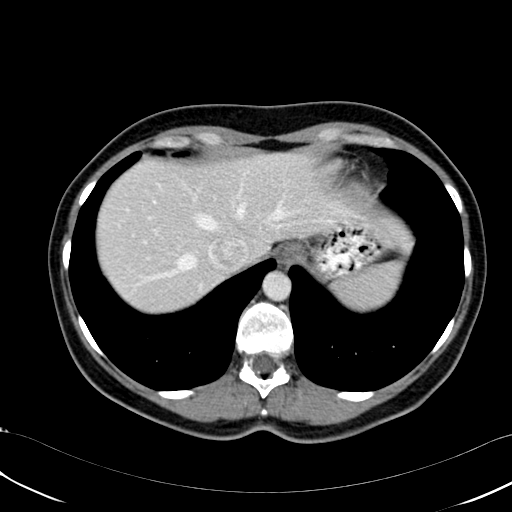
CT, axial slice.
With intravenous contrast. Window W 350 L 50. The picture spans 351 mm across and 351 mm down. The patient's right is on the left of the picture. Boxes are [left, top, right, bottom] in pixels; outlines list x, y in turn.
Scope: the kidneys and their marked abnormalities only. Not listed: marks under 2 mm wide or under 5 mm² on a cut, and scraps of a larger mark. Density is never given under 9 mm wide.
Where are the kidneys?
No kidney is on this slice, which lies less than 3 cm above the level of the kidneys.
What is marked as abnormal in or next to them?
None.